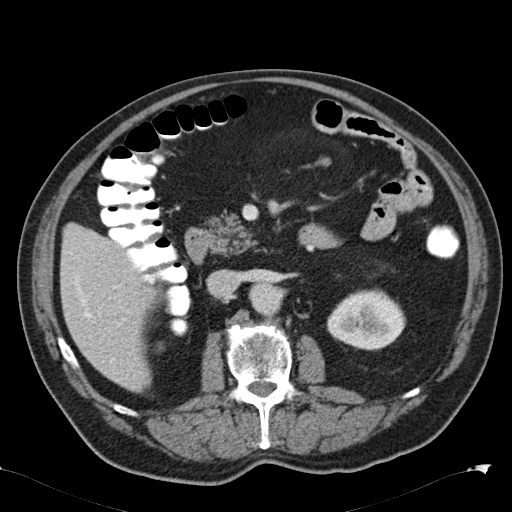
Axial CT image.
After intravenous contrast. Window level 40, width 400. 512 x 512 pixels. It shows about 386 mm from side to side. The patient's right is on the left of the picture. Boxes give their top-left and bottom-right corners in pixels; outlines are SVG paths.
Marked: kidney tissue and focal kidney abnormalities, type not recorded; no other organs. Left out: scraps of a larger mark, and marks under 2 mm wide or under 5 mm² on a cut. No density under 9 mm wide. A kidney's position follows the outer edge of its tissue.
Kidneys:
The right kidney is not seen on this cut. Left kidney tissue: outline M358 292L385 293L401 309L403 317L405 318V326L403 327L402 332L397 338V340L392 342L385 348L374 350L355 348L352 345L346 344L345 342L338 340L329 332L328 320L330 314L345 298Z; the slice crosses its upper pole.
No focal abnormality is recorded in the left kidney on this cut.